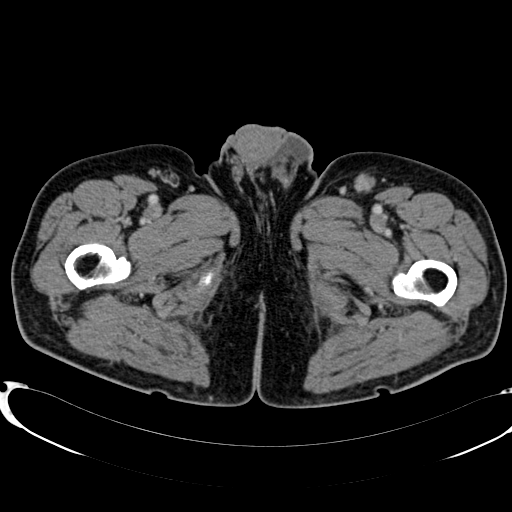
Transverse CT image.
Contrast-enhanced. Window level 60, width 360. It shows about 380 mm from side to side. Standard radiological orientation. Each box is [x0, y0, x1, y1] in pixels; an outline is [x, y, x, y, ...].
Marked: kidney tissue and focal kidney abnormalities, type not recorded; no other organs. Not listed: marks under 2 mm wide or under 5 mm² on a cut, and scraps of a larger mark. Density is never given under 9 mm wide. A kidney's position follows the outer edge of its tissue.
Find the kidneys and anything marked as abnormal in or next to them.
This slice is roughly 22 cm below the level of the kidney and shows no kidney.